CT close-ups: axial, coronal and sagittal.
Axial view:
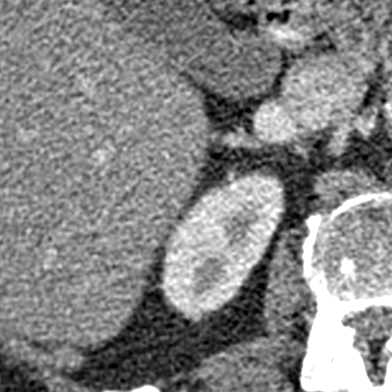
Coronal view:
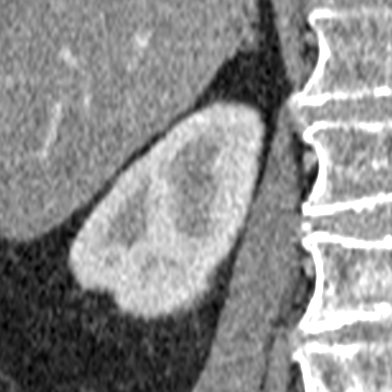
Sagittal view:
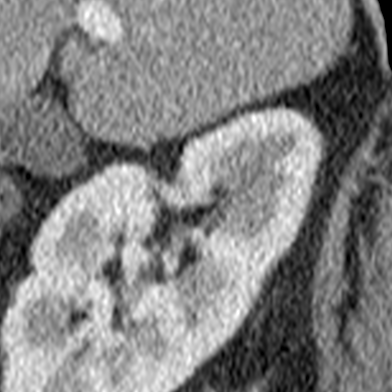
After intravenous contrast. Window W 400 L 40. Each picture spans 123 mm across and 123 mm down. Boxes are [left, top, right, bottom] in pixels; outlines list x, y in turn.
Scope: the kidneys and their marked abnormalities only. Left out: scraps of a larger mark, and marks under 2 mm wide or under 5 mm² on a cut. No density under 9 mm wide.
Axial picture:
Right kidney tissue: [162, 174, 285, 315].
No focal abnormality is marked in the right kidney on this image.
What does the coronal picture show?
The right renal parenchyma is at [69, 95, 259, 316].
The right kidney shows no marked lesion here.
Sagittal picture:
Right kidney tissue: [0, 104, 322, 391] (partly outside the picture).
The right kidney shows no marked lesion here.